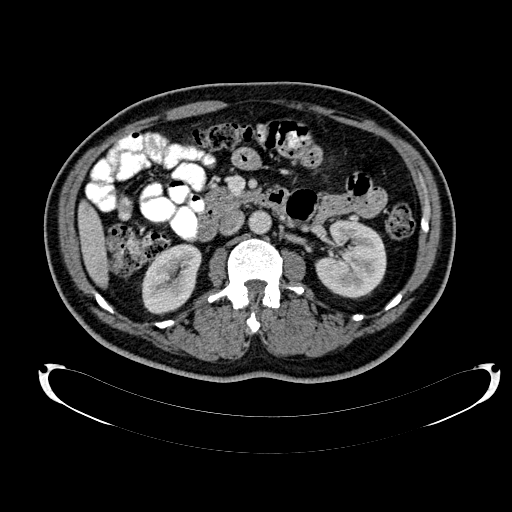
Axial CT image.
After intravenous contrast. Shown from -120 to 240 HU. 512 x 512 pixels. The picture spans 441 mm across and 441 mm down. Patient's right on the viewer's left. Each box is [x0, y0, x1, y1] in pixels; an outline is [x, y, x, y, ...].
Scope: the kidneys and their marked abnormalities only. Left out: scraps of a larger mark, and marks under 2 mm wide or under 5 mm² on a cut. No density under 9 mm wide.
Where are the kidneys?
Right kidney tissue: outline [178, 245, 193, 245, 201, 253, 201, 264, 199, 269, 197, 270, 194, 289, 192, 291, 192, 294, 187, 299, 187, 301, 182, 304, 179, 308, 166, 312, 153, 312, 145, 307, 143, 300, 143, 282, 146, 272, 149, 270, 152, 262, 160, 253]. Left kidney tissue: outline [339, 221, 356, 222, 366, 225, 374, 230, 383, 241, 385, 253, 387, 255, 387, 266, 385, 267, 385, 273, 382, 281, 369, 294, 365, 296, 347, 297, 333, 293, 320, 281, 317, 274, 316, 262, 319, 259, 333, 258, 337, 260, 346, 261, 349, 260, 352, 256, 348, 248, 353, 244, 350, 240, 348, 240, 345, 243, 340, 240, 334, 241, 332, 238, 330, 231, 331, 226]; the slice crosses its interpolar region.
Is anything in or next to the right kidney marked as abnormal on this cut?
No. The right kidney shows no marked focal lesion here.
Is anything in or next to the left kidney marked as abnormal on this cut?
No. No focal abnormality is marked in the left kidney on this image.